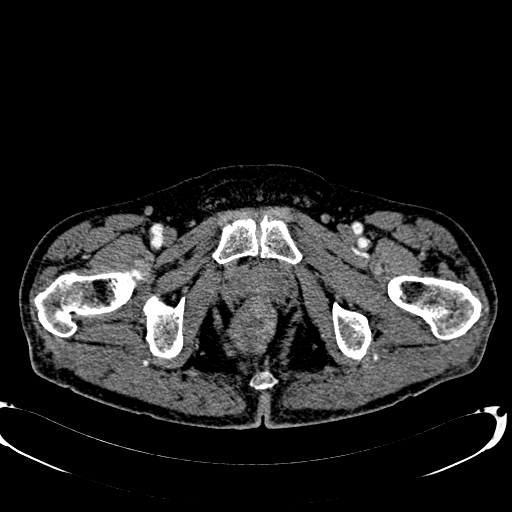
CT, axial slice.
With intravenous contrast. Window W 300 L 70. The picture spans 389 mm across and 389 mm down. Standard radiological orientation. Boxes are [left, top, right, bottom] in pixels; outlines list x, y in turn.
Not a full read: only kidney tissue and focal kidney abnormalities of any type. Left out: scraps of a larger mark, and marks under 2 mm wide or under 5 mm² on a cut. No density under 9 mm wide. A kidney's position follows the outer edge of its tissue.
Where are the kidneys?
The slice lies below the level of the kidney, by roughly 20 cm; no kidney tissue is cut.
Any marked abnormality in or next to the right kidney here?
No.
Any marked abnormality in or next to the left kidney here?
No.